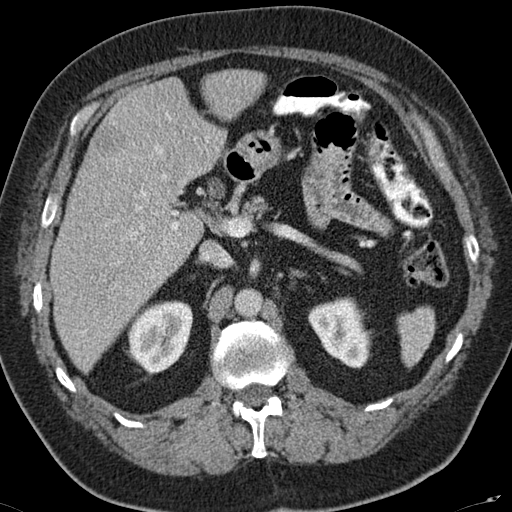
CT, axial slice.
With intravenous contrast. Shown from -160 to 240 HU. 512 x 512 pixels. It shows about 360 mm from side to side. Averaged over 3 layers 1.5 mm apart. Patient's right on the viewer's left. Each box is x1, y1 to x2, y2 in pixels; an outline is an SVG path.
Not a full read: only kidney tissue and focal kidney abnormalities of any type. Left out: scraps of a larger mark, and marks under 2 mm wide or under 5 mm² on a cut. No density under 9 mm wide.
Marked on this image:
The right renal parenchyma is at x1=127 y1=300 x2=194 y2=375, cut through its upper pole. Left kidney tissue: x1=307 y1=297 x2=372 y2=369; the slice crosses its upper pole.
No abnormality is recorded in either kidney on this cut.